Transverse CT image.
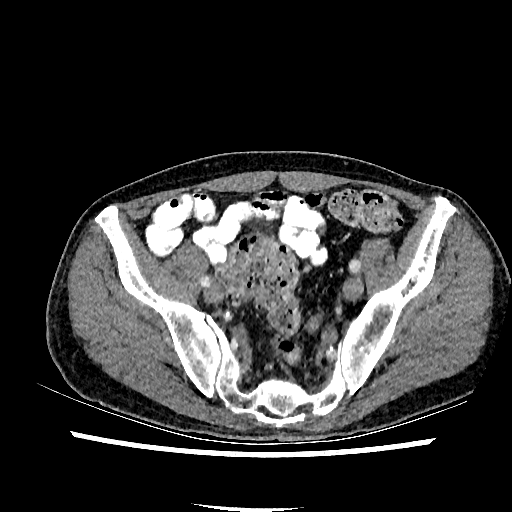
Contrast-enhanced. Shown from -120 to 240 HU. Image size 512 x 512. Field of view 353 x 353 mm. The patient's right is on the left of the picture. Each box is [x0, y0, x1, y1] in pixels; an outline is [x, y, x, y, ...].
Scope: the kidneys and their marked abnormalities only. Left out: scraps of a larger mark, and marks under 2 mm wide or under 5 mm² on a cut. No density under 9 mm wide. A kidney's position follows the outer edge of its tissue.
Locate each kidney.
No kidney is on this slice, which lies about 12 cm below the level of the kidneys.
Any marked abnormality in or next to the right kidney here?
No.
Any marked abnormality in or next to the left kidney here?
No.